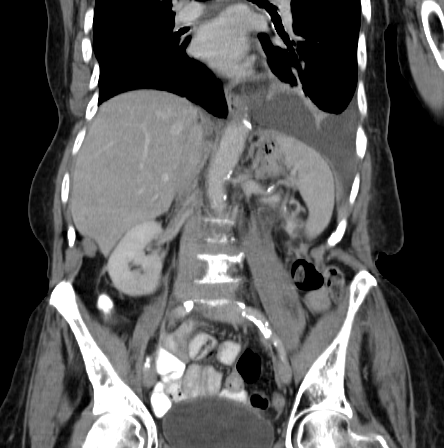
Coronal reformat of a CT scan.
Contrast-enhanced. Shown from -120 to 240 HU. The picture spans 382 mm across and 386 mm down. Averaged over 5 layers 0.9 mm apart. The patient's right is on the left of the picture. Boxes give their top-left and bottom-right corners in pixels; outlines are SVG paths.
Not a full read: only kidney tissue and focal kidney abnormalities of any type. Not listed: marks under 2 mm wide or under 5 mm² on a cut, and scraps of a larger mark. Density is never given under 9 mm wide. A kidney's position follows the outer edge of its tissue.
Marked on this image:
The right renal parenchyma is at x1=105 y1=219 x2=164 y2=299. Left kidney tissue: x1=284 y1=219 x2=301 y2=237.
No focal abnormality is marked in either kidney on this image.